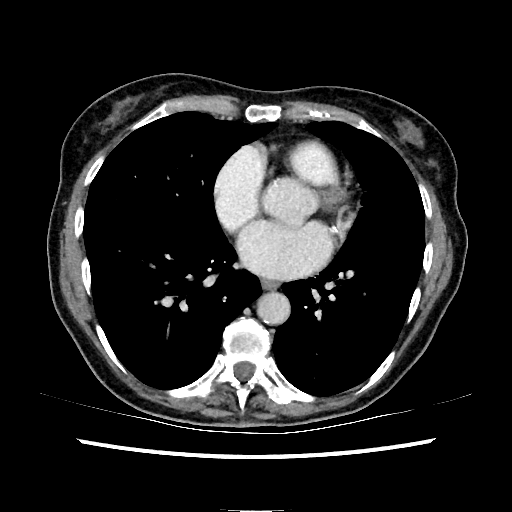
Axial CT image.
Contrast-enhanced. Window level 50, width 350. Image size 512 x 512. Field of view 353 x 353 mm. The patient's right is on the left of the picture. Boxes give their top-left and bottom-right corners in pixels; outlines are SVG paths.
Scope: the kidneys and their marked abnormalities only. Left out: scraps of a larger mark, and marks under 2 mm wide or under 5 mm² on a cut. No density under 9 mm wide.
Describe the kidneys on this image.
The slice lies above the level of the kidneys, by roughly 10 cm; no kidney tissue is cut.